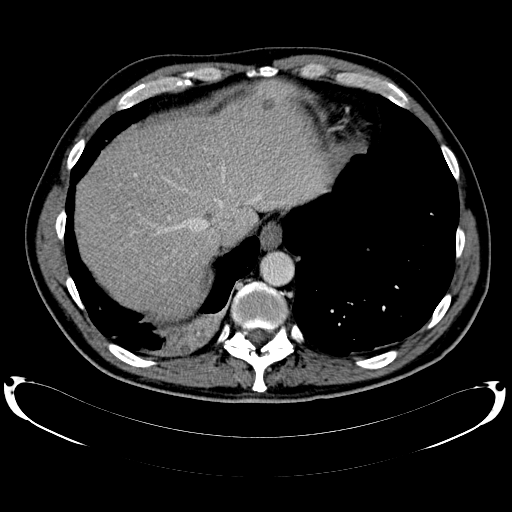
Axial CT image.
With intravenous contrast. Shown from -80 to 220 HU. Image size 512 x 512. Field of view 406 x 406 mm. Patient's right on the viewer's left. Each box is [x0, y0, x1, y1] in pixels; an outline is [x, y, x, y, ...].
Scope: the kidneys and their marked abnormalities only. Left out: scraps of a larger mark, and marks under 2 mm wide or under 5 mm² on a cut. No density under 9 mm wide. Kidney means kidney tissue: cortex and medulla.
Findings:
This slice is roughly 5 cm above the level of the kidneys and shows no kidney.